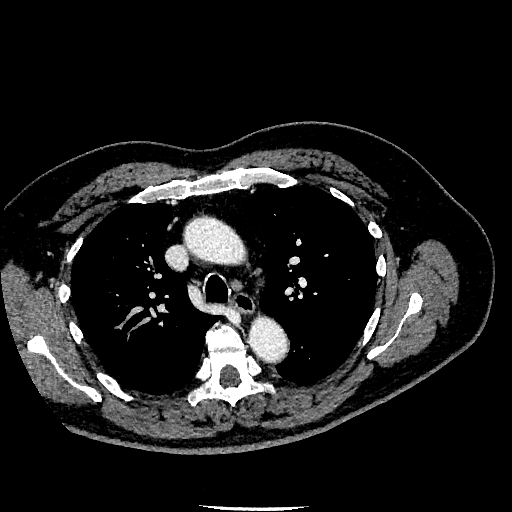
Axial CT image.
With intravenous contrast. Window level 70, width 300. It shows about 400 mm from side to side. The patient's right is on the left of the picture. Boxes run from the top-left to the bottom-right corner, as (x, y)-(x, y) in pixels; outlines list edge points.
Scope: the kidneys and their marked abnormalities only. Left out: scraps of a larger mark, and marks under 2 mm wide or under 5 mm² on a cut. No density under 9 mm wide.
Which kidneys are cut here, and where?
No kidney is on this slice, which lies roughly 15 cm above the level of the kidney.
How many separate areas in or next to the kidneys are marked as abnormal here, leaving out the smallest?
None.